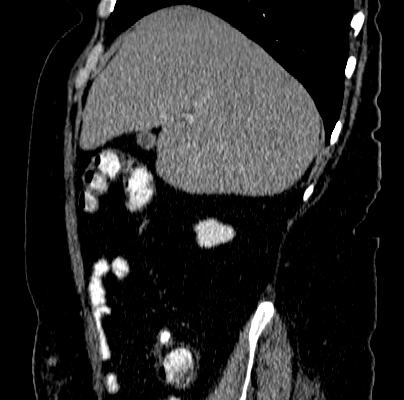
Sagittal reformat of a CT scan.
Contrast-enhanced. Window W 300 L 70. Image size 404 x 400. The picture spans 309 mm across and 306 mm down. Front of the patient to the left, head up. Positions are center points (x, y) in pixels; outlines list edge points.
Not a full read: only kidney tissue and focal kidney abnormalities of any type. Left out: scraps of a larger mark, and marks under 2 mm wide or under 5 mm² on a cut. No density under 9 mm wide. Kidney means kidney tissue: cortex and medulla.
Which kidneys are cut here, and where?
Right kidney tissue: outline (212, 218) (216, 219) (219, 223) (228, 223) (233, 232) (232, 238) (221, 245) (214, 245) (212, 247) (202, 247) (198, 244) (198, 234) (196, 224) (202, 219) (211, 219).
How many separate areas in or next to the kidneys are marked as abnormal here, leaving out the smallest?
None.
No focal abnormality is marked in the right kidney on this image.